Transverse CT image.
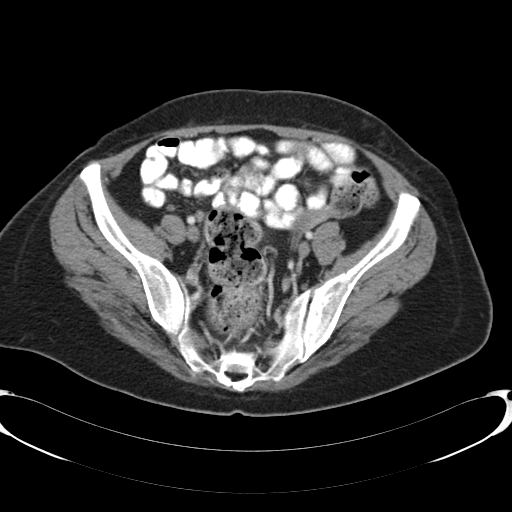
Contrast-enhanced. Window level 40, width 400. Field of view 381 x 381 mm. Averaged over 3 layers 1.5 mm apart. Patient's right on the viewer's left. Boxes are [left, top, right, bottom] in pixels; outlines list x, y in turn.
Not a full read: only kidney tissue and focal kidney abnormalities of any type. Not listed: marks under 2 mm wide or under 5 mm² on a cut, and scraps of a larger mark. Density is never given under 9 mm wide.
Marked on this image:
No kidney is on this slice, which lies roughly 9 cm below the level of the kidneys.